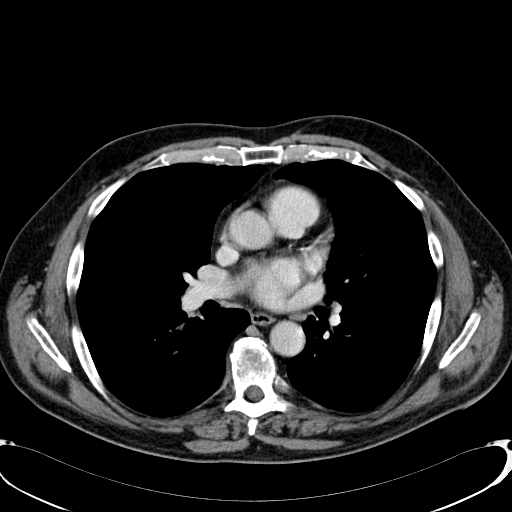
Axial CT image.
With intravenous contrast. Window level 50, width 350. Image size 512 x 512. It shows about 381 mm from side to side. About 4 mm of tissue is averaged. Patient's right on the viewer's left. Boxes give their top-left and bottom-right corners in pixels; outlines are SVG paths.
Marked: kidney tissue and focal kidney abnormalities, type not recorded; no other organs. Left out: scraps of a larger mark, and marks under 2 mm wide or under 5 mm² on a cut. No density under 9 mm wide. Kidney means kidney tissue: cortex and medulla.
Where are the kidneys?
This slice is roughly 16 cm above the level of the kidneys and shows no kidney.
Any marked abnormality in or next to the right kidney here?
No.
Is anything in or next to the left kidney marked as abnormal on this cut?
No.